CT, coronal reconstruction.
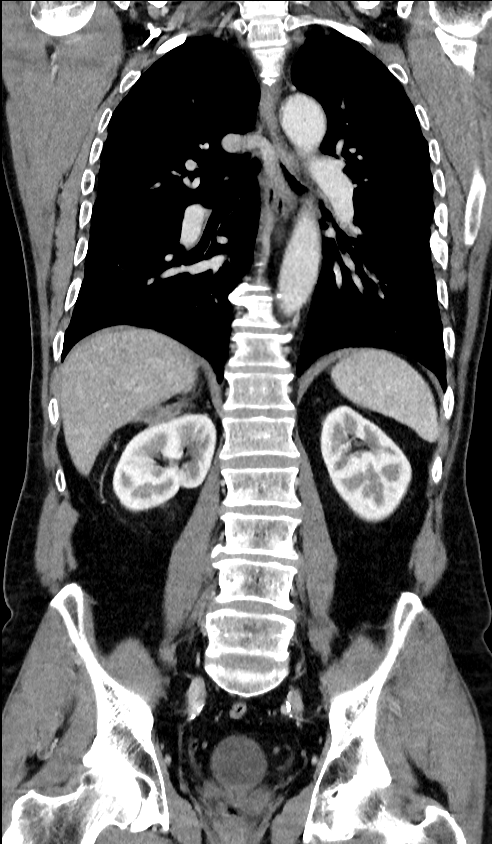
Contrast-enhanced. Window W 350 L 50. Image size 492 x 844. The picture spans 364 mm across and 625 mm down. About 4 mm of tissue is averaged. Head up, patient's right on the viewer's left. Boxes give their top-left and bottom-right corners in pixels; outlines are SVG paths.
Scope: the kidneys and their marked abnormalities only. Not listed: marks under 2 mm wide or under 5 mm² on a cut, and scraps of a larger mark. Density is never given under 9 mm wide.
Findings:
Right kidney tissue: outline M191 414L207 416L210 419L215 431V446L211 464L201 485L193 489L182 487L168 502L154 508L146 510H131L127 508L120 501L113 487V476L116 466L121 459L127 445L133 438L142 431L156 424L178 419Z. The left renal parenchyma is at x1=319 y1=403 x2=413 y2=522.
Mass next to the right kidney, 37 x 12 mm, outline M172 404H183L185 407L171 420L167 422L149 423L137 420L138 415L141 412L161 409L167 405Z; probably arising from the adrenal gland; average density 55 HU, lower than the kidney tissue beside it (about 180 HU).
No focal abnormality is marked in the left kidney on this image.